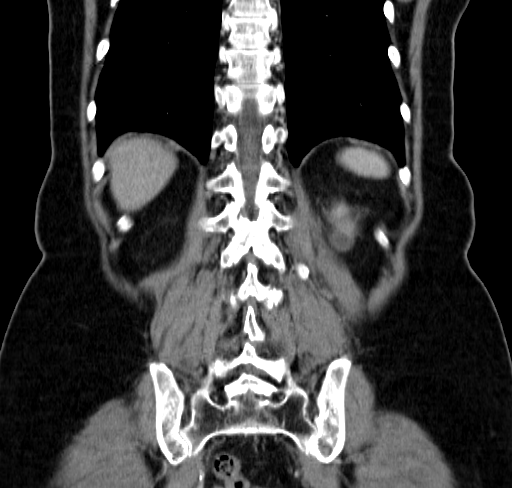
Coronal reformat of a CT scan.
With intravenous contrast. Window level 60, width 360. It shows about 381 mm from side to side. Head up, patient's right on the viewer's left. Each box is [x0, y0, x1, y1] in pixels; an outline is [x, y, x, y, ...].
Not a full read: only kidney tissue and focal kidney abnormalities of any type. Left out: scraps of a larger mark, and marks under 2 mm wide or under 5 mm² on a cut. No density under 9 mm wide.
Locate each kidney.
The right kidney is not seen on this cut. Left kidney tissue: outline [340, 205, 344, 205, 349, 208, 351, 212, 355, 225, 355, 239, 354, 241, 346, 234, 343, 233, 339, 232, 331, 234, 332, 214, 333, 211].
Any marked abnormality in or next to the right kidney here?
None to list on this cut.
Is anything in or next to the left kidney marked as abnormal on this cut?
Yes. The left kidney has a focal lesion of 1.9 x 1.4 cm, at [328, 231, 354, 253]; mean about 20 HU, near water density.